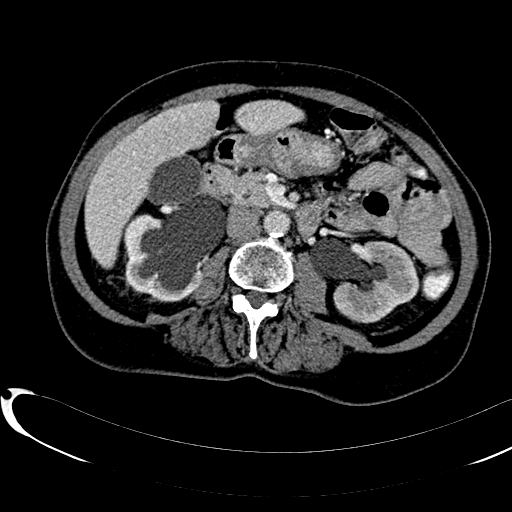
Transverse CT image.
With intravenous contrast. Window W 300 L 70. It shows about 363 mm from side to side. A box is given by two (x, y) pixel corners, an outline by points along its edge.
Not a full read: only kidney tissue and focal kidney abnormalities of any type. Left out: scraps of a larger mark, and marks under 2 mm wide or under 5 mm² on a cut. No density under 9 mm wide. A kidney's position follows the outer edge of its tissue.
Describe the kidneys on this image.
Right kidney tissue: outline (142, 215) (151, 215) (156, 217) (160, 220) (160, 226) (157, 231) (149, 230) (144, 235) (144, 238) (142, 240) (141, 246) (150, 255) (150, 259) (142, 267) (141, 274) (145, 277) (149, 277) (157, 272) (159, 275) (161, 285) (171, 290) (186, 286) (195, 275) (201, 275) (197, 289) (180, 301) (160, 301) (133, 289) (129, 284) (127, 279) (127, 269) (130, 263) (127, 258) (124, 236) (127, 225). Left kidney tissue: outline (369, 241) (386, 241) (387, 243) (395, 244) (401, 247) (409, 255) (410, 259) (413, 261) (413, 264) (415, 265) (417, 277) (419, 278) (419, 291) (417, 292) (415, 298) (410, 300) (408, 303) (404, 303) (403, 305) (397, 306) (391, 313) (389, 313) (384, 319) (380, 320) (379, 322) (360, 323) (354, 322) (353, 320) (341, 315) (334, 306) (333, 295) (337, 286) (343, 284) (344, 282) (351, 285) (355, 285) (353, 287) (358, 288) (361, 291) (369, 291) (374, 282) (381, 281) (385, 277) (385, 273) (387, 273) (385, 272) (384, 268) (378, 262) (373, 261) (364, 246), at the level of its mid portion.
No focal lesion is recorded in either kidney on this cut.